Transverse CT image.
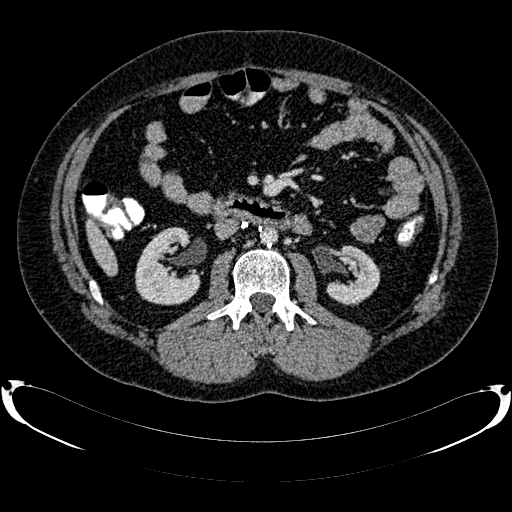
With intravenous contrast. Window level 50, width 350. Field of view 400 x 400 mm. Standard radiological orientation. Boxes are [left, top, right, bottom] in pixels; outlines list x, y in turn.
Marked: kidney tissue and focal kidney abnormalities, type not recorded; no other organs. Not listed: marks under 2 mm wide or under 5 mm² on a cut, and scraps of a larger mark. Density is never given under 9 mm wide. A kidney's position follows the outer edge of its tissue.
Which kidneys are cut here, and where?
The right renal parenchyma is at [134, 226, 202, 307]; the slice crosses its interpolar region. Left kidney tissue: [324, 243, 382, 307].
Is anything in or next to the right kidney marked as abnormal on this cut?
No. No focal abnormality is marked in the right kidney on this image.
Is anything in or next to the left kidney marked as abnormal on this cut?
No. The left kidney shows no marked abnormality here.